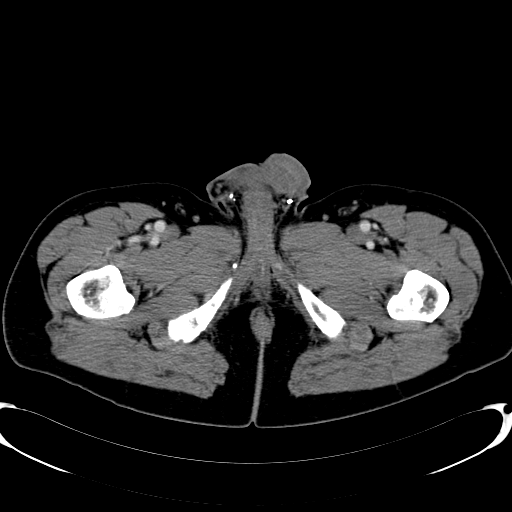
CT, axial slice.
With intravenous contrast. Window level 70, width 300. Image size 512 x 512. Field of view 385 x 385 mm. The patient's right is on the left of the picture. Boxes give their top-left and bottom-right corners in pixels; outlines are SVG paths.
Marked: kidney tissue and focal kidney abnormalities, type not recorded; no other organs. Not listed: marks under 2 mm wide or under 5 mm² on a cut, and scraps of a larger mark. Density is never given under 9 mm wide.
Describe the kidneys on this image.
No kidney is on this slice, which lies about 22 cm below the level of the kidneys.